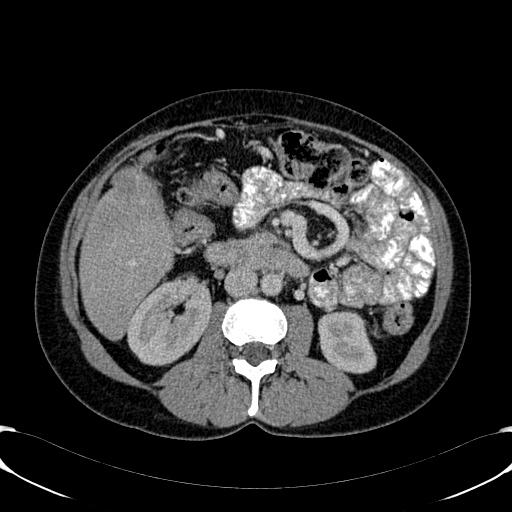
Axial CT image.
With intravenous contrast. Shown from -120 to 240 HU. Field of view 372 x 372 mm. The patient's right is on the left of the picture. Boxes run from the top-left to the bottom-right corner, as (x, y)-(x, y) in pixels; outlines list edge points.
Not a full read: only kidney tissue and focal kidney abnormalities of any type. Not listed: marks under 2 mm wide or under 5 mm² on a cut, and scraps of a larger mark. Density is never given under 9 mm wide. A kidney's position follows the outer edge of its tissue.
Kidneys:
Right kidney tissue: (126, 277)-(214, 368); the slice crosses its middle third. The left renal parenchyma is at (316, 311)-(378, 375), cut through its lower third.
No abnormality is recorded in either kidney on this cut.